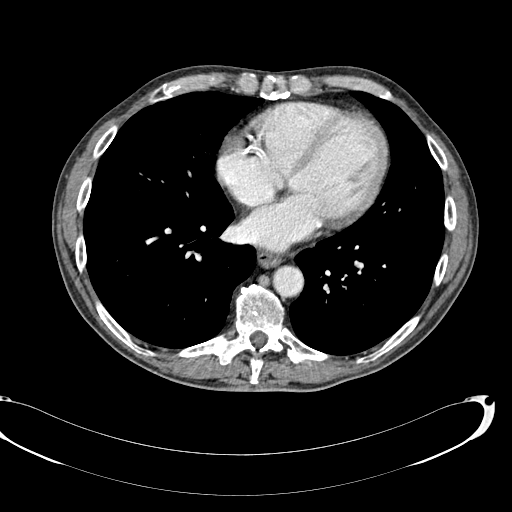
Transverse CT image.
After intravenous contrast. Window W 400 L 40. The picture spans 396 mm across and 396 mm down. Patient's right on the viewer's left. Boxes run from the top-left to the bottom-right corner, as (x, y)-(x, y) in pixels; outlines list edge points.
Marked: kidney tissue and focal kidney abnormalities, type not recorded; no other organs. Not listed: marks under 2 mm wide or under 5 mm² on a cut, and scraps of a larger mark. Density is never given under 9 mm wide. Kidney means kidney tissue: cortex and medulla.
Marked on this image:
This slice is roughly 8 cm above the level of the kidney and shows no kidney.